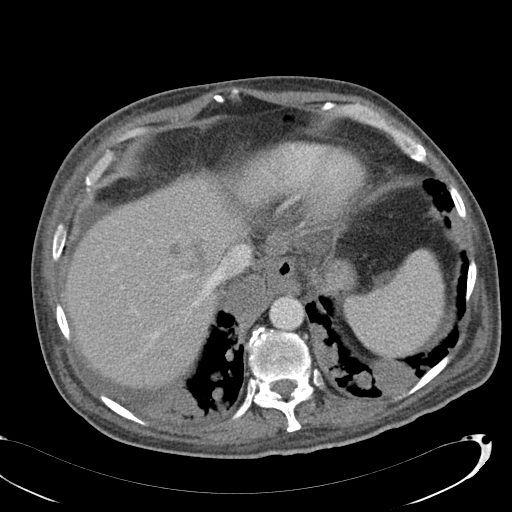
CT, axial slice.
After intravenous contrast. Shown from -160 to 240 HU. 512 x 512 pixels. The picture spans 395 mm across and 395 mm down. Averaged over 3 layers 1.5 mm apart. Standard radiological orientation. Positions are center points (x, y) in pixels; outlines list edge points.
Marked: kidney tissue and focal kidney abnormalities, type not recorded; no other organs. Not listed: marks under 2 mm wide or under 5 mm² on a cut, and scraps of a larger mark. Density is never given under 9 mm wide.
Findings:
This slice is roughly 3 cm above the level of the kidneys and shows no kidney.